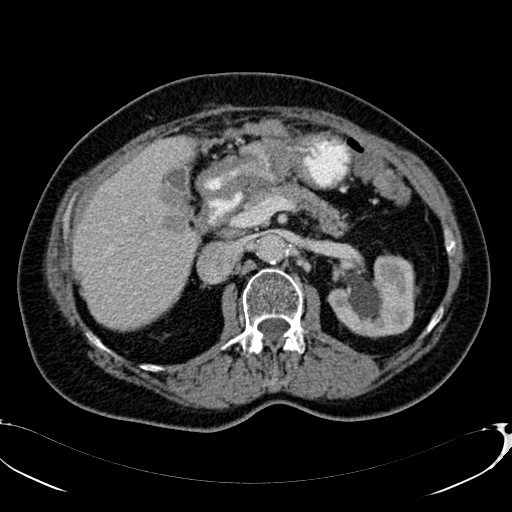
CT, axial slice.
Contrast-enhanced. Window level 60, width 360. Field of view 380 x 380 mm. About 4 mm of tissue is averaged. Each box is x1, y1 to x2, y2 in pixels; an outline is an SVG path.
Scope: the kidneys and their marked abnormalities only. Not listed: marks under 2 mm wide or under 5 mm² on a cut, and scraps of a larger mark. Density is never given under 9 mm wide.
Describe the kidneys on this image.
The right kidney ends at about this level. Left kidney tissue: outline M383 255H394L408 261L414 269V322L412 326L407 330L395 336L368 337L356 334L349 330L337 317L335 311L329 303V295L334 290H346L349 292L348 299L353 309L363 320H370L379 316L381 313V305L383 301L375 286L374 266L375 260Z, cut through its middle third.
The left kidney shows no marked focal lesion here.